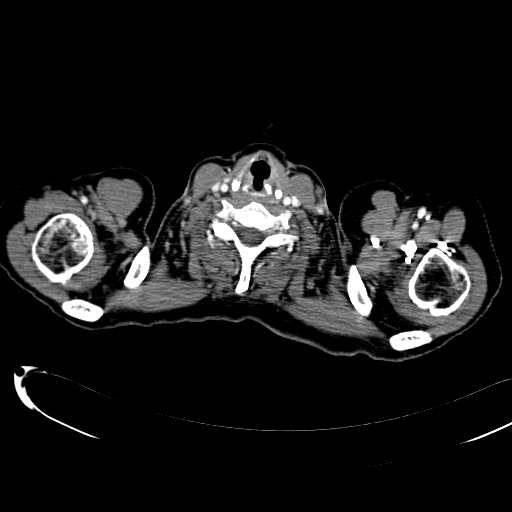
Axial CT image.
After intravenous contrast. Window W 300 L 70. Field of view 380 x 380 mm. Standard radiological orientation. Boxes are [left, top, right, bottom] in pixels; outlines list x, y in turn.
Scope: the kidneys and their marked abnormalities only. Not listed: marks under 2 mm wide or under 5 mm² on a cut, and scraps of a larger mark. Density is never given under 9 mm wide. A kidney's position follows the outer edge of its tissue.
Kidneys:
The slice lies above the level of the kidneys, by about 27 cm; no kidney tissue is cut.